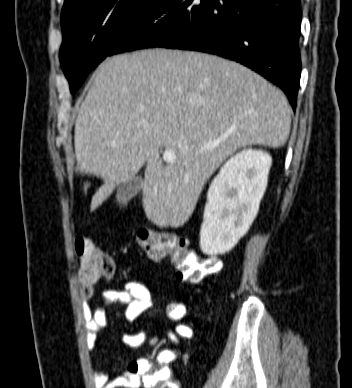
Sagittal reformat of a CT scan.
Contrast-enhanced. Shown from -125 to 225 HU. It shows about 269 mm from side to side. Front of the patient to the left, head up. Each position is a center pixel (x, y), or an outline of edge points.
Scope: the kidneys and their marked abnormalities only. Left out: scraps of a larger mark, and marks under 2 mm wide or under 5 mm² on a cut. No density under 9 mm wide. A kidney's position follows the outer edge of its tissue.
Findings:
Right kidney tissue: outline (241, 151) (263, 151) (270, 155) (272, 159) (272, 165) (268, 172) (267, 188) (263, 193) (262, 199) (258, 207) (258, 211) (246, 235) (244, 235) (229, 251) (227, 251) (223, 255) (210, 257) (200, 248) (200, 230) (202, 228) (204, 208) (207, 203) (208, 190) (212, 183) (212, 180) (219, 173) (221, 167) (229, 159).
The right kidney shows no marked abnormality here.